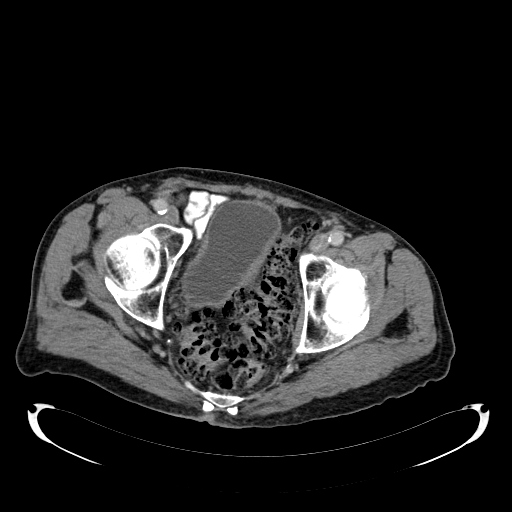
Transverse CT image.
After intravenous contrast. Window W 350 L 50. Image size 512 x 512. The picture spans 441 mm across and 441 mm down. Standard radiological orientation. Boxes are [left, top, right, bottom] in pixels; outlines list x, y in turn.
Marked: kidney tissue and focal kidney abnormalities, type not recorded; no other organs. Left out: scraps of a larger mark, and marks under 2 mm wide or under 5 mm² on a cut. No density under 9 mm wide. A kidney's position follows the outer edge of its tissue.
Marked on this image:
No kidney is on this slice, which lies roughly 11 cm below the level of the kidneys.